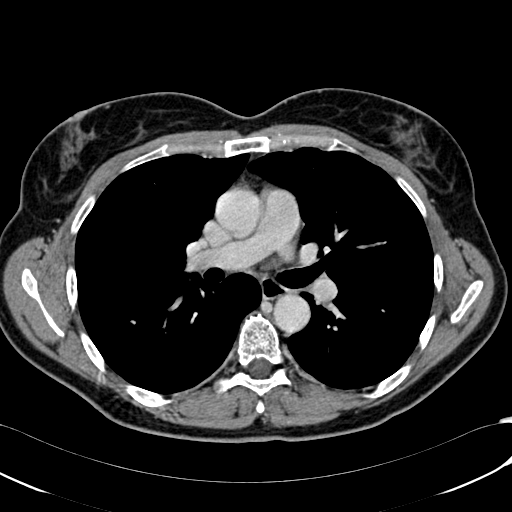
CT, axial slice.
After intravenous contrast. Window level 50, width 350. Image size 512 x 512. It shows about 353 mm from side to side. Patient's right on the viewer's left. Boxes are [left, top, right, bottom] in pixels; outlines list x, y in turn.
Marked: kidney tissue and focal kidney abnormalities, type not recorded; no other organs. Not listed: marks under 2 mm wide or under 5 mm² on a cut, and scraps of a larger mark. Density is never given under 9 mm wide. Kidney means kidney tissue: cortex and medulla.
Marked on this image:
The slice lies above the level of the kidneys, by roughly 15 cm; no kidney tissue is cut.